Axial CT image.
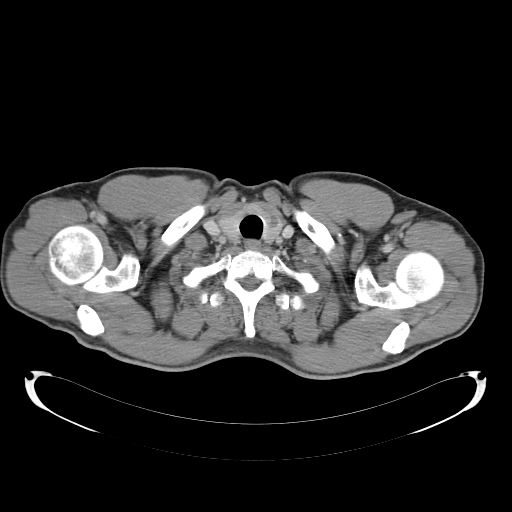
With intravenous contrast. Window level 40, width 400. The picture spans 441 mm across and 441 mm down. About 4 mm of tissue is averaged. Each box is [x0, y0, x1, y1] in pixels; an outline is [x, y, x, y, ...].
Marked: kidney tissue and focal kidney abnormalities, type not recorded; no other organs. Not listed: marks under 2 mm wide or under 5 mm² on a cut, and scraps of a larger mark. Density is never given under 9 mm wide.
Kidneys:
The slice lies above the level of the kidneys, by roughly 29 cm; no kidney tissue is cut.